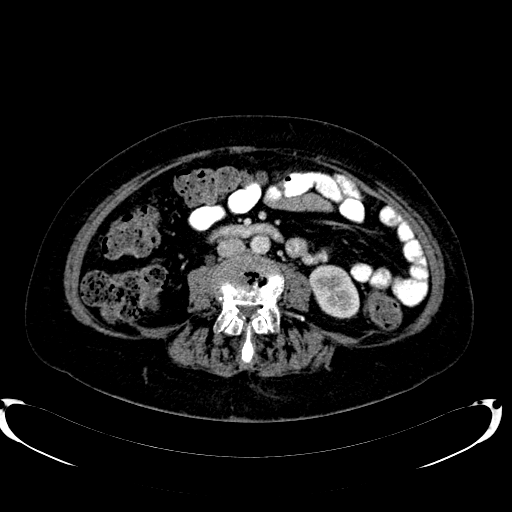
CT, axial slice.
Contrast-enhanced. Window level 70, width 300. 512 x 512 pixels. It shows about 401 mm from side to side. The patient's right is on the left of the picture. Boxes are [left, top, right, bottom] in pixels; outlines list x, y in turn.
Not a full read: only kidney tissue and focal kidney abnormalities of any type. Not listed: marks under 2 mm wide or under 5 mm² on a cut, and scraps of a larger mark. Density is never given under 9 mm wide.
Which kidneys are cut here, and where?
The right kidney is not seen on this cut. Left kidney tissue: outline [322, 266, 336, 266, 341, 268, 343, 271, 347, 273, 351, 281, 354, 283, 359, 295, 359, 309, 358, 313, 354, 317, 333, 317, 332, 315, 324, 312, 320, 308, 317, 298, 315, 297, 312, 290, 310, 275, 312, 274, 315, 268], at the level of its lower pole.
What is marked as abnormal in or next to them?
The left kidney shows no marked focal lesion here.